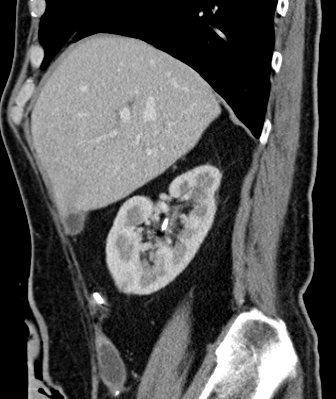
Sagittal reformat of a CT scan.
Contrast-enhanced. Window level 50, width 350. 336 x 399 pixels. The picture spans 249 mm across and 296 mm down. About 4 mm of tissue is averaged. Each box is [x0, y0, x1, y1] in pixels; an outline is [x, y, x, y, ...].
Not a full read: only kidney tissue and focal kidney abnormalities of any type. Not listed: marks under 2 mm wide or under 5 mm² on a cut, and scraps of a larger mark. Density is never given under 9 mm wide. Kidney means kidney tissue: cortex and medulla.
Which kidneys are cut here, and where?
Right kidney tissue: outline [201, 165, 213, 165, 216, 167, 220, 172, 221, 182, 216, 194, 216, 213, 213, 219, 212, 226, 209, 229, 197, 252, 186, 268, 180, 274, 167, 286, 161, 288, 155, 293, 130, 294, 125, 292, 123, 286, 115, 283, 108, 267, 106, 255, 108, 236, 121, 206, 128, 199, 135, 195, 147, 196, 151, 200, 153, 208, 145, 221, 138, 228, 138, 235, 140, 241, 146, 246, 146, 250, 140, 256, 141, 259, 150, 264, 152, 264, 153, 251, 160, 245, 165, 243, 168, 239, 175, 239, 178, 232, 183, 226, 183, 221, 185, 217, 189, 214, 193, 207, 190, 202, 190, 199, 187, 196, 172, 197, 170, 194, 170, 185, 173, 180, 179, 175].
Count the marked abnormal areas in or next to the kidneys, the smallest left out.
One.
Right renal abnormality, at [115, 283, 126, 293]; seen only at its margin on this cut.